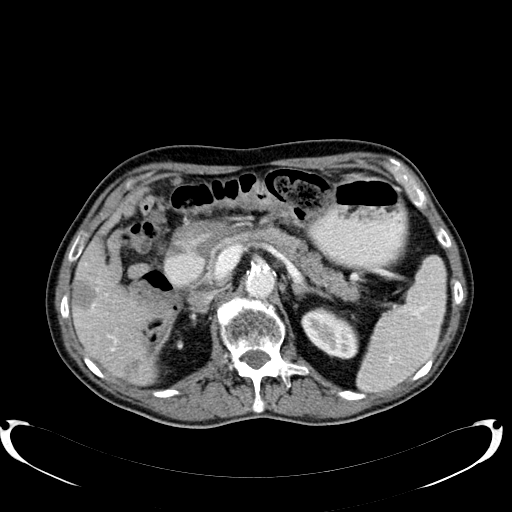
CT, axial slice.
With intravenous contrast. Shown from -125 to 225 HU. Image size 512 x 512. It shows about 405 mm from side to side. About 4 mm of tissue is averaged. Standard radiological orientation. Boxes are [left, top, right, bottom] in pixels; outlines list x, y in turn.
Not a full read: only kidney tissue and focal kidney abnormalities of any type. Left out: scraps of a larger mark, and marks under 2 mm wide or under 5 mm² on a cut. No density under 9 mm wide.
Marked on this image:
The right kidney is not seen on this cut. Left kidney tissue: [300, 308, 360, 361], cut through its upper pole.
The left kidney shows no marked focal lesion here.